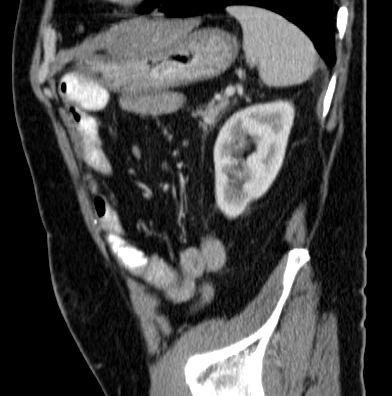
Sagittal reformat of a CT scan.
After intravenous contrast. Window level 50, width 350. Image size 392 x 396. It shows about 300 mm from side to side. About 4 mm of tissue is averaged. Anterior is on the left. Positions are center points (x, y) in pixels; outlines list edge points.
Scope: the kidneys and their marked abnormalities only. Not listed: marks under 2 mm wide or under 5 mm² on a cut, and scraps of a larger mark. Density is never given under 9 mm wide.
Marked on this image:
Left kidney tissue: outline (276, 100) (289, 102) (292, 105) (295, 112) (282, 166) (274, 182) (266, 193) (252, 202) (243, 214) (238, 217) (229, 218) (220, 210) (216, 201) (214, 160) (215, 142) (223, 125) (233, 114) (253, 104) (269, 103).